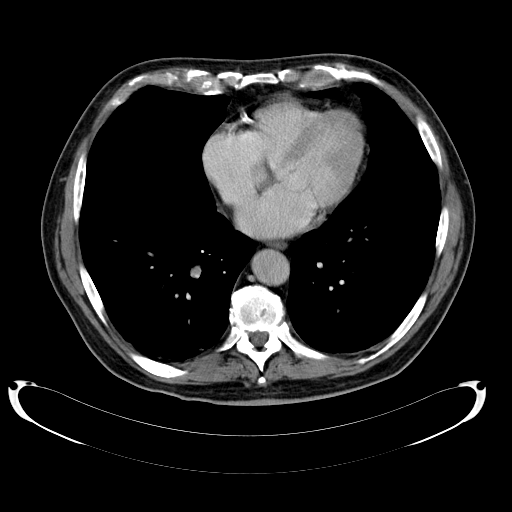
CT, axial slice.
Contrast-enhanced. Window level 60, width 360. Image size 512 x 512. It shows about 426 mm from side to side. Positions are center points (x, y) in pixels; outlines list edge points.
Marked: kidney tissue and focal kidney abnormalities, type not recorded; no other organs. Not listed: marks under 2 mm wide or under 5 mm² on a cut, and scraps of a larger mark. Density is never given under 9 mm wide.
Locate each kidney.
The slice lies above the level of the kidneys, by roughly 8 cm; no kidney tissue is cut.
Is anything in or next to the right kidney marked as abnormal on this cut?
No.
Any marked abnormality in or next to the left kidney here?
No.